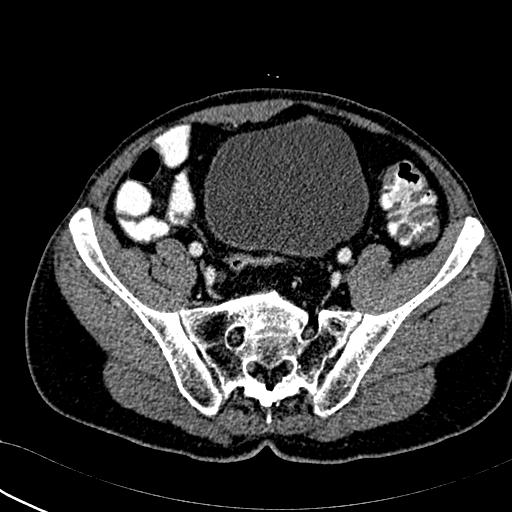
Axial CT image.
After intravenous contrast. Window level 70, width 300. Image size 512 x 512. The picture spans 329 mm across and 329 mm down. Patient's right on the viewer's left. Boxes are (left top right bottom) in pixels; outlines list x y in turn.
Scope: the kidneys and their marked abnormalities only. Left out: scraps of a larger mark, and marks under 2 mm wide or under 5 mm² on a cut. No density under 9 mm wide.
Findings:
The slice lies below the level of the kidney, by roughly 9 cm; no kidney tissue is cut.